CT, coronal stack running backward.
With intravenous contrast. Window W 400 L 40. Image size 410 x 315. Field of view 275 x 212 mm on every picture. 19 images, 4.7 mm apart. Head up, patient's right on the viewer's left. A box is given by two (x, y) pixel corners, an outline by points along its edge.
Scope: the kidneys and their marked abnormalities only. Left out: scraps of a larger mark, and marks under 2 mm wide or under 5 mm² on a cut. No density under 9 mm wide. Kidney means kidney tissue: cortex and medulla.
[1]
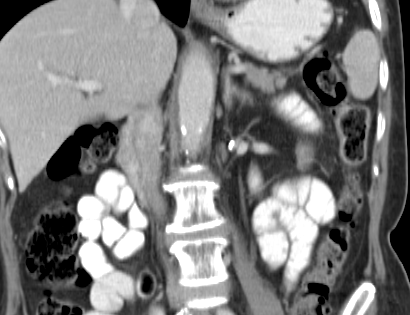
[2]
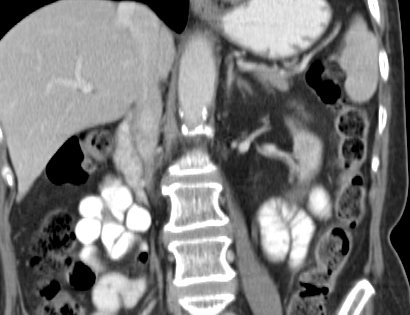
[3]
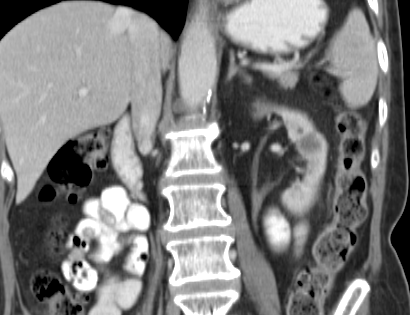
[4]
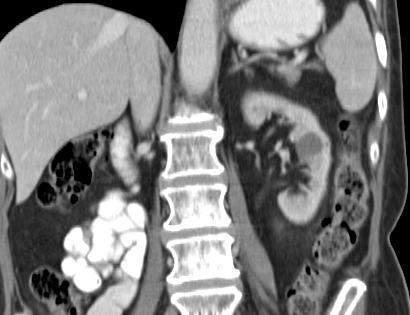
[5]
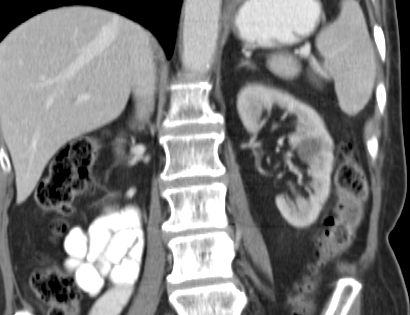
The left kidney comes into view on image 1. On image 1, left kidney (296, 144)-(313, 167). Abnormality of the left kidney, anterior interpolar region, 5 by 4 mm, on image 3 at (297, 127)-(304, 135). Another abnormality on the left continues beyond image 5.
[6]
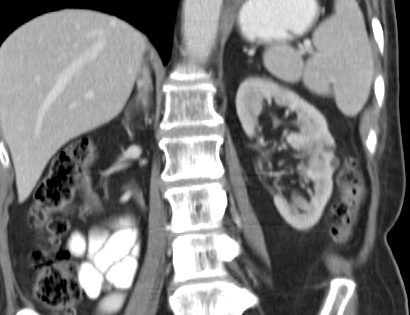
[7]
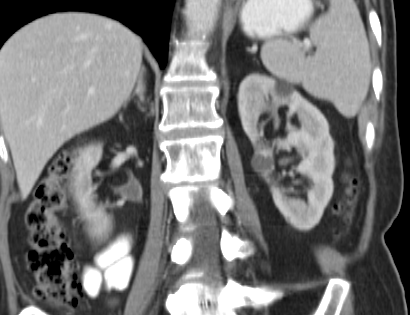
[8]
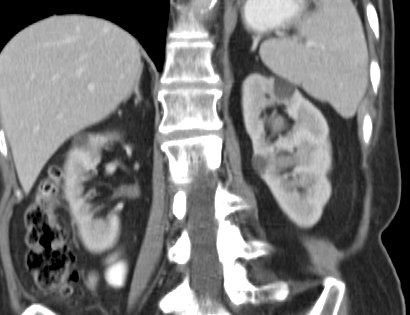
The right kidney comes into view on image 7. Image 7: right kidney (71, 142)-(113, 239) and left kidney outline (251, 74) (263, 74) (266, 76) (275, 77) (275, 91) (280, 97) (286, 98) (294, 90) (297, 91) (303, 98) (314, 105) (321, 112) (329, 126) (329, 131) (334, 141) (335, 152) (334, 173) (332, 176) (333, 193) (332, 198) (324, 209) (323, 216) (317, 225) (311, 230) (300, 231) (292, 226) (280, 212) (272, 198) (272, 185) (278, 185) (291, 196) (296, 198) (306, 200) (308, 197) (308, 191) (311, 184) (307, 178) (301, 176) (298, 171) (298, 154) (293, 148) (285, 150) (281, 148) (279, 144) (281, 141) (284, 141) (287, 138) (289, 133) (293, 129) (299, 127) (298, 119) (296, 116) (291, 116) (289, 110) (286, 107) (276, 107) (273, 105) (273, 100) (271, 99) (269, 102) (270, 104) (266, 107) (259, 118) (257, 141) (255, 143) (252, 142) (244, 131) (238, 103) (238, 94) (241, 83) (247, 76). 10 by 7 mm abnormality of the left kidney, lateral part, at the junction of the lower pole and interpolar region, seen from image 5 to 6; on image 6 it is at (329, 154)-(341, 171). Abnormality of the left kidney, anterolateral interpolar region, 19 by 16 mm, on images 3 to 6, widest on image 4 at (294, 132)-(324, 159); average density 30 HU, hypodense to the adjacent parenchyma (110 HU). The left kidney has an abnormality of 8 by 5 mm, lateral interpolar region, on image 6 at (323, 144)-(337, 153). The left kidney has an abnormality of 16 by 14 mm, medial interpolar region, on images 7 to 8, widest on image 7 at (250, 153)-(274, 176); average density 10 HU, near water density. An abnormality on the right continues beyond image 8. A further abnormality on the left goes on past image 8.
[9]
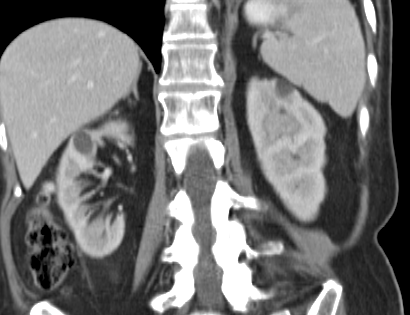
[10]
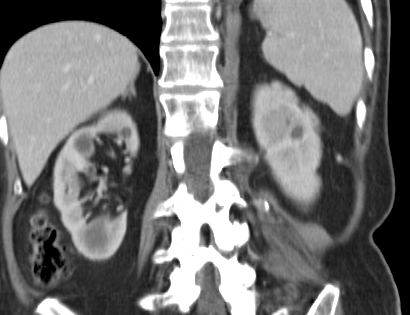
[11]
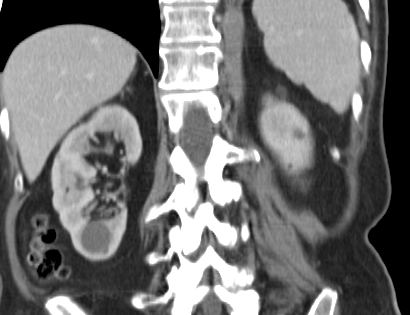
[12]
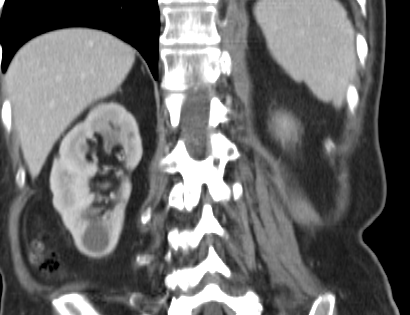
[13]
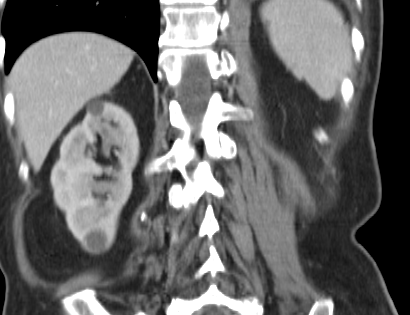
Image 9: right kidney outline (111, 122) (124, 123) (126, 125) (126, 133) (128, 135) (131, 135) (133, 143) (129, 143) (127, 141) (121, 141) (116, 138) (103, 138) (96, 146) (95, 157) (93, 162) (82, 175) (80, 186) (84, 202) (87, 205) (91, 216) (89, 219) (91, 222) (95, 219) (114, 220) (123, 214) (124, 230) (120, 243) (114, 251) (106, 256) (92, 256) (80, 247) (65, 217) (63, 209) (59, 203) (58, 171) (61, 159) (72, 138) (76, 148) (80, 152) (83, 154) (89, 154) (92, 150) (93, 145) (90, 136) (86, 131) (89, 129) (100, 129) and left kidney outline (274, 78) (277, 79) (277, 93) (281, 97) (284, 98) (288, 96) (293, 90) (297, 90) (301, 96) (318, 112) (324, 123) (326, 130) (326, 158) (323, 171) (326, 185) (326, 194) (320, 205) (318, 213) (309, 221) (302, 221) (299, 219) (286, 206) (281, 199) (281, 196) (277, 193) (271, 183) (265, 178) (262, 169) (262, 164) (258, 159) (248, 125) (247, 91) (249, 83) (252, 80) (256, 79) (267, 81) (272, 80). The left kidney has an abnormality of 16 by 16 mm, lateral upper pole, on images 6 to 9, widest on image 8 at (273, 77)-(298, 101); mean about 0 HU, near water density. Abnormality of the left kidney, medial interpolar region, 6 by 4 mm, seen on image 10, (259, 146)-(268, 158). Abnormality of the right kidney, anterolateral part, at the junction of the interpolar region and upper pole, 17 by 12 mm, on images 8 to 10, widest on image 9 at (72, 131)-(94, 155); average density 10 HU, close to water in density, hypodense to the adjacent parenchyma (120 HU). Abnormality of the right kidney, anteromedial upper pole, 8 by 6 mm, on image 10 at (120, 126)-(132, 141). Abnormality of the left kidney, on image 11 at (287, 162)-(293, 170); under 5 mm on this cut. 10 by 8 mm abnormality of the left kidney, posterior interpolar region, on images 10 to 11, widest on image 10 at (290, 123)-(305, 140). Abnormality of the right kidney, lateral part, at the junction of the interpolar region and upper pole, 6 by 5 mm, seen on image 12, (54, 153)-(62, 161). Abnormality of the right kidney, seen on image 12, (128, 132)-(134, 139); smaller than 5 mm in this plane. Abnormality of the right kidney, lower pole, 23 by 19 mm, on images 10 to 13, widest on image 11 at (81, 221)-(110, 255); average density 25 HU, hypodense to the adjacent parenchyma (115 HU). Another abnormality on the right continues beyond image 13. Left kidney: last seen on image 12.
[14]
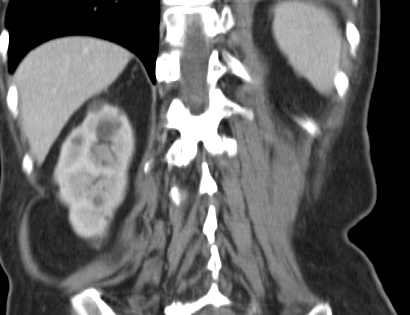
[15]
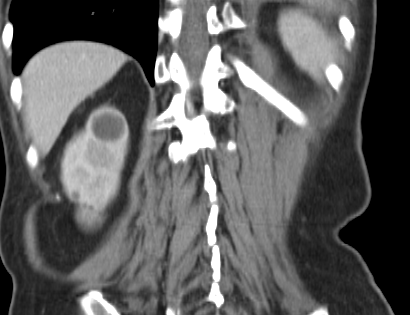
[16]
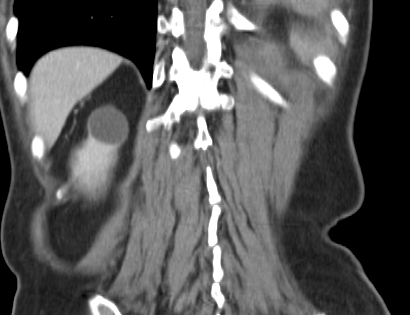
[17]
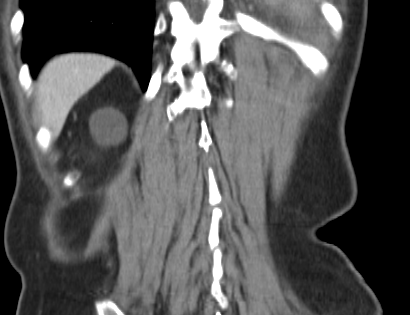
Image 16: right kidney outline (90, 131) (97, 140) (105, 143) (114, 144) (117, 146) (115, 162) (106, 186) (99, 194) (92, 194) (90, 196) (86, 196) (80, 190) (79, 184) (73, 179) (72, 173) (73, 159) (78, 151) (82, 148) (83, 142) (87, 139) (87, 133). The right kidney has an abnormality of 6 by 4 mm, posteromedial part, at the junction of the lower pole and interpolar region, seen on image 14, (103, 216)-(111, 222). Abnormality of the right kidney, posteromedial part, at the junction of the lower pole and interpolar region, 8 by 7 mm, on image 14 at (92, 194)-(104, 208). 6 by 6 mm abnormality of the right kidney, lateral upper pole, seen on image 14, (72, 136)-(82, 146). 13 by 11 mm abnormality of the right kidney, upper pole, seen from image 13 to 14; on image 13 it is at (86, 98)-(105, 118); attenuation near 15 HU, close to water in density, lower than the kidney tissue beside it (about 95 HU). The right kidney has an abnormality of 5 by 4 mm, upper pole, on image 14 at (117, 106)-(125, 116). Abnormality of the right kidney, posterior part, at the junction of the lower pole and interpolar region, 7 by 4 mm, seen on image 15, (82, 203)-(87, 209). Abnormality of the right kidney, posterior interpolar region, 6 by 5 mm, seen from image 15 to 16; on image 15 it is at (70, 191)-(80, 202). A further abnormality on the right goes on past image 17. Right kidney: last seen on image 16.
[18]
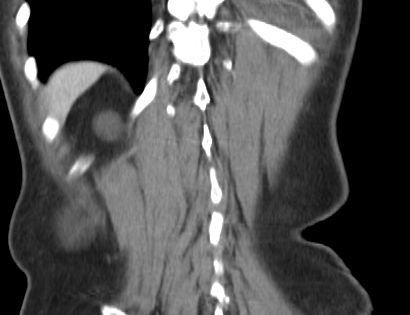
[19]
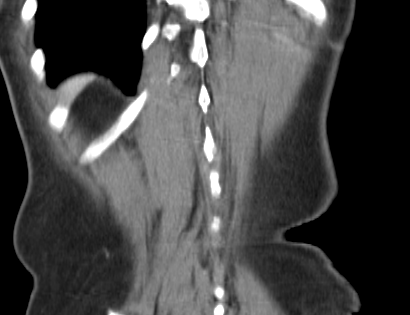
Abnormality of the right kidney, posterior upper pole, 30 by 26 mm, on images 14 to 18, widest on image 16 at (87, 104)-(130, 146); average density 10 HU, close to water in density.
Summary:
Right kidney: about 11 cm long, about 100 mL of kidney tissue, 13 marked abnormalities seen on these images.
The left kidney measures about 11.5 cm from pole to pole (tissue volume about 110 mL), with nine marked abnormalities seen on these images.